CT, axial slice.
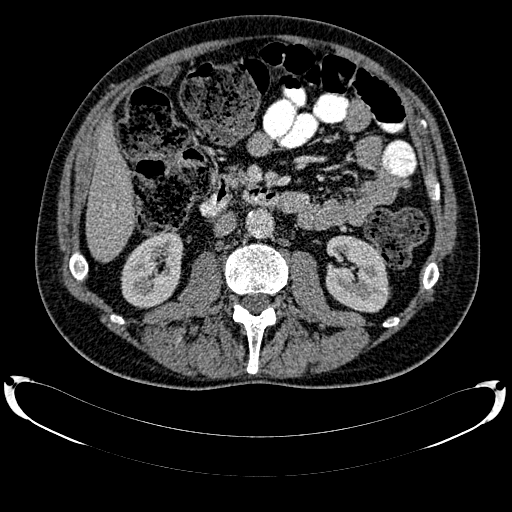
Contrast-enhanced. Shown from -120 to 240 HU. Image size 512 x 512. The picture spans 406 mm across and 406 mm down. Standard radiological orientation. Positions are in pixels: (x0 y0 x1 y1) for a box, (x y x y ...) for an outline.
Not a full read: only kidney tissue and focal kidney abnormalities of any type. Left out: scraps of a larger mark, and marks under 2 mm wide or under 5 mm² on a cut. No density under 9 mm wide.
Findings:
Right kidney (120 231 185 309). The left renal parenchyma is at (324 234 390 315).
No focal abnormality is marked in either kidney on this image.